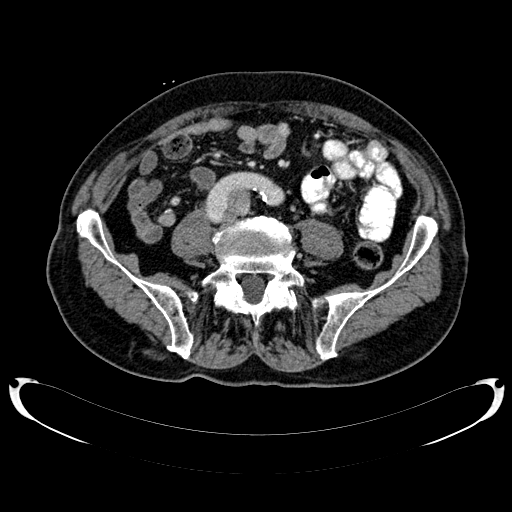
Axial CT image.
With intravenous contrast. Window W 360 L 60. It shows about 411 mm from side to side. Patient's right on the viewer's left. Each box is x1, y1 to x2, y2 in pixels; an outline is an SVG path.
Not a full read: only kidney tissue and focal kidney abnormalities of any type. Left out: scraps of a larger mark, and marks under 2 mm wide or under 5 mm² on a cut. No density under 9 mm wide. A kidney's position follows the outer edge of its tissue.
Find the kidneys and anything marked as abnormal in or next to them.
No kidney is on this slice, which lies about 3 cm below the level of the kidneys.